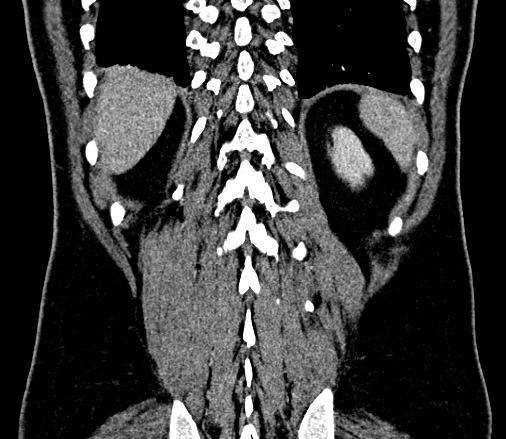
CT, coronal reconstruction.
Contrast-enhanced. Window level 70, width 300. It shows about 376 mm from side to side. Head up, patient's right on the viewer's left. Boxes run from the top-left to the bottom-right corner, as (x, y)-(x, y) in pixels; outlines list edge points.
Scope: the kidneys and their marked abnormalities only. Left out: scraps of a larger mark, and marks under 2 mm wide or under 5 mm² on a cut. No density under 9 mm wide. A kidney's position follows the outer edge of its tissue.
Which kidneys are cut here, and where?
The right kidney is not seen on this cut. The left renal parenchyma is at (331, 127)-(374, 186).
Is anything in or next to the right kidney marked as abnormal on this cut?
No.
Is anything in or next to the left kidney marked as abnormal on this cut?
No. The left kidney shows no marked focal lesion here.